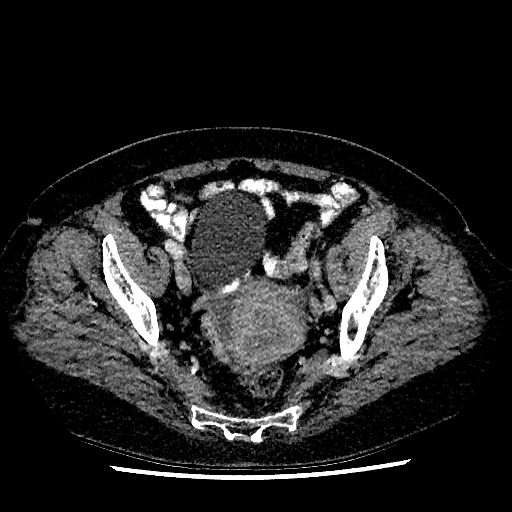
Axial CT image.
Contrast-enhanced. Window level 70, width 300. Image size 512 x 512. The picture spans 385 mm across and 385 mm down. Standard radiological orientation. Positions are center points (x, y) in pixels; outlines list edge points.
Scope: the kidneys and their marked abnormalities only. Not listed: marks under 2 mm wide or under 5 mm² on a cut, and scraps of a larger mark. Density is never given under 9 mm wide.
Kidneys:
This slice is about 12 cm below the level of the kidneys and shows no kidney.